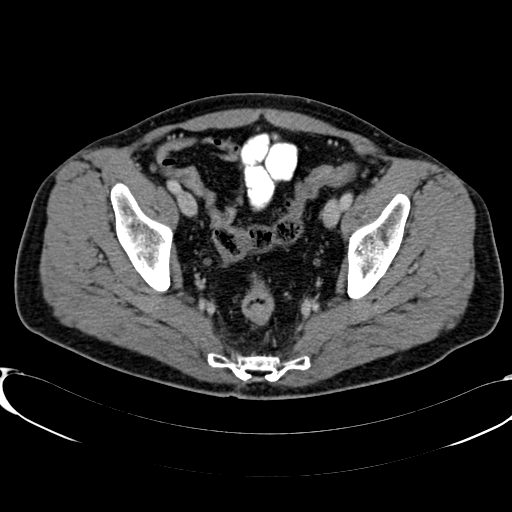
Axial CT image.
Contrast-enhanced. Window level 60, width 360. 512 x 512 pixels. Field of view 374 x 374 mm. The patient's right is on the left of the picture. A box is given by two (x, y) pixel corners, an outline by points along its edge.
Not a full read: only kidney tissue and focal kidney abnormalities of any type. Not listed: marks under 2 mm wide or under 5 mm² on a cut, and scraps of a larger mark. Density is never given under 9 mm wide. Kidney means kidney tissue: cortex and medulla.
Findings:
This slice is roughly 15 cm below the level of the kidneys and shows no kidney.